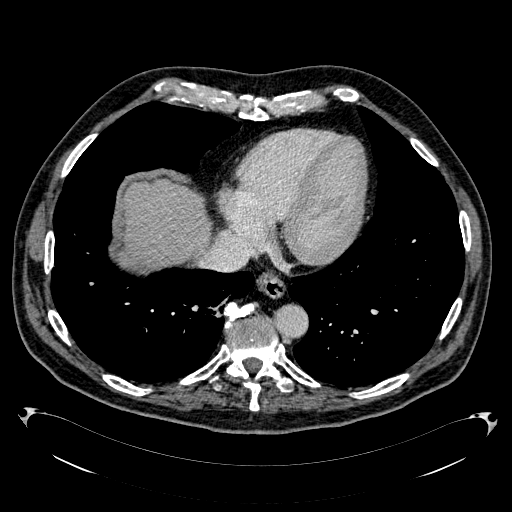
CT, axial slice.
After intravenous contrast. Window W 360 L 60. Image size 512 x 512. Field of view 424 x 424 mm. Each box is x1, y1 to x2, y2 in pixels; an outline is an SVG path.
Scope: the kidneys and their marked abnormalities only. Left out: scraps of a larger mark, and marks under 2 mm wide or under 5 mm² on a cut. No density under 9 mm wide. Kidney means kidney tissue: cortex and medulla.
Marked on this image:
This slice is roughly 7 cm above the level of the kidney and shows no kidney.